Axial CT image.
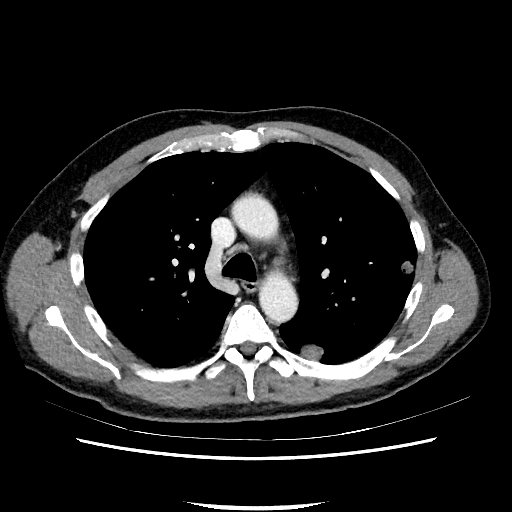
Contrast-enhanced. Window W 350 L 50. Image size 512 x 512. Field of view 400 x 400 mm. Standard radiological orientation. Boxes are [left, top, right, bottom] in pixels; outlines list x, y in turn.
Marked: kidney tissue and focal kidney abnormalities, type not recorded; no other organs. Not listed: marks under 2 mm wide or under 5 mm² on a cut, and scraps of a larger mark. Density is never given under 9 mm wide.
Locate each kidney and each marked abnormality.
This slice is about 18 cm above the level of the kidneys and shows no kidney.